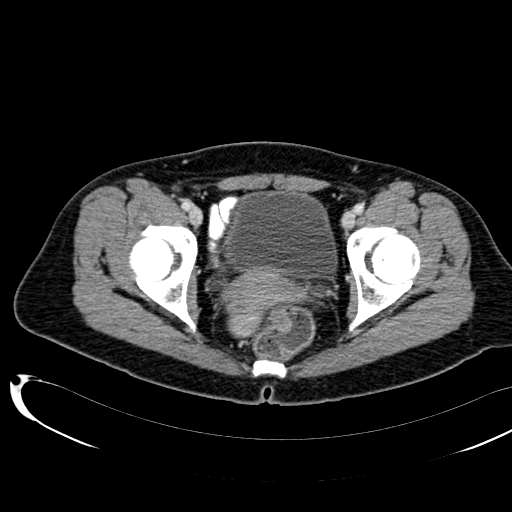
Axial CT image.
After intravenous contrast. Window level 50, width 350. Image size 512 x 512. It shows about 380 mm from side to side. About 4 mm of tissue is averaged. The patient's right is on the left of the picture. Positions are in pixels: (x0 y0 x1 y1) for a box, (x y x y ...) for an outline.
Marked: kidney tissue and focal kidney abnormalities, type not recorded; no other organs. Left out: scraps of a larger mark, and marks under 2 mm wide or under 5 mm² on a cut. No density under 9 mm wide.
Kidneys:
This slice is about 15 cm below the level of the kidneys and shows no kidney.